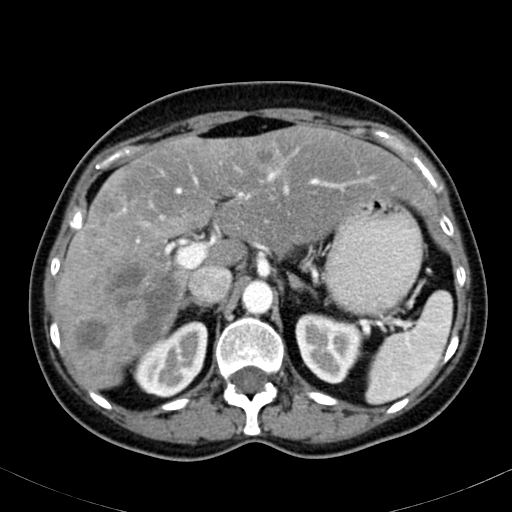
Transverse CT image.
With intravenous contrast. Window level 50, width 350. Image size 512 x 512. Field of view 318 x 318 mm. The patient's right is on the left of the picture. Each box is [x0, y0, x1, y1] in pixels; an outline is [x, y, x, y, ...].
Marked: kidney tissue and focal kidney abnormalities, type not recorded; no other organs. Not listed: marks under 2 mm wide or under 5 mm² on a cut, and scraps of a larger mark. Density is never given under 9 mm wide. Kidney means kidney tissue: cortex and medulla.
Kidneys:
Right kidney tissue: outline [193, 321, 203, 323, 208, 332, 206, 355, 200, 372, 194, 377, 193, 381, 187, 388, 182, 392, 175, 394, 174, 396, 161, 397, 145, 392, 137, 383, 134, 376, 138, 363, 158, 343, 166, 340, 180, 327], cut through its upper third. Left kidney tissue: outline [306, 314, 316, 314, 337, 321, 353, 324, 361, 331, 361, 343, 357, 349, 356, 357, 346, 372, 346, 376, 342, 382, 326, 382, 325, 380, 317, 376, 305, 363, 301, 354, 298, 341, 296, 339, 296, 327, 299, 319]; the slice crosses its upper third.
No lesion is recorded in either kidney on this cut.